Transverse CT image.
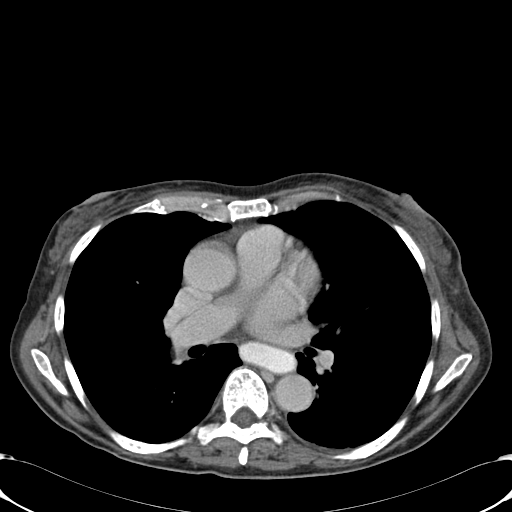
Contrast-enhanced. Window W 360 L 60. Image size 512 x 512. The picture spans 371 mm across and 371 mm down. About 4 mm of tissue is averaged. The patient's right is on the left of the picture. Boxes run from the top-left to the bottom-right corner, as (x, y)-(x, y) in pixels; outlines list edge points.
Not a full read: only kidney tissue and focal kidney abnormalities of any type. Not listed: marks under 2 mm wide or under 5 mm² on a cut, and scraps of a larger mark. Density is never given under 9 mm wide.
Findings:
This slice is about 17 cm above the level of the kidneys and shows no kidney.